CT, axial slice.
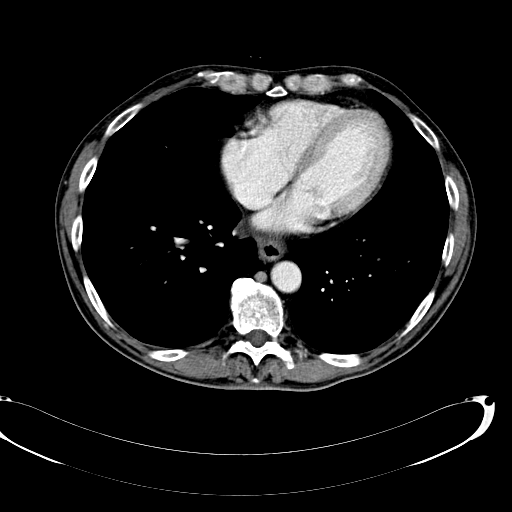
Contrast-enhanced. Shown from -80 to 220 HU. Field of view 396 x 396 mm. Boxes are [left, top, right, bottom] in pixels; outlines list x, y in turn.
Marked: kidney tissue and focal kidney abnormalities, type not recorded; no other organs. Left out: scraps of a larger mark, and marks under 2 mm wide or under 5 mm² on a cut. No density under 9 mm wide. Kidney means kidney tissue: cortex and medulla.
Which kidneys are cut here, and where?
No kidney is on this slice, which lies roughly 7 cm above the level of the kidney.
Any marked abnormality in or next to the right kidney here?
No.
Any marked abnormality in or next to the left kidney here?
No.